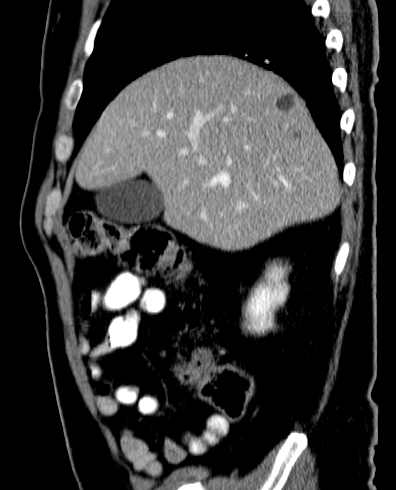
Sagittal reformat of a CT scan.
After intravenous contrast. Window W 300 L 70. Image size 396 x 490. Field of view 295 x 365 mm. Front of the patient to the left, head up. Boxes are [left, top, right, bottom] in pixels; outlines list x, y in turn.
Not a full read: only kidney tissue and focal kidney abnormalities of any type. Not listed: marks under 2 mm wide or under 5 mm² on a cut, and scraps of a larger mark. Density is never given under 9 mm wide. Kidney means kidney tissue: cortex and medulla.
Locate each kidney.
Right kidney tissue: [242, 262, 290, 335].
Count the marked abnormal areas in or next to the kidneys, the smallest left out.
None.
No focal abnormality is recorded in the right kidney on this cut.